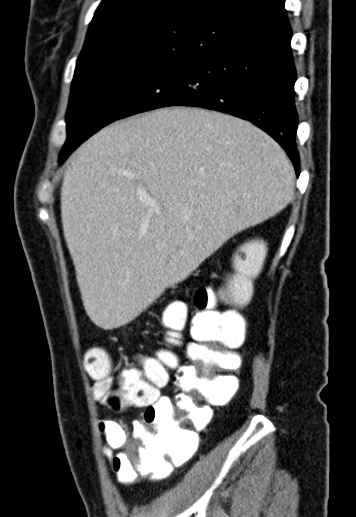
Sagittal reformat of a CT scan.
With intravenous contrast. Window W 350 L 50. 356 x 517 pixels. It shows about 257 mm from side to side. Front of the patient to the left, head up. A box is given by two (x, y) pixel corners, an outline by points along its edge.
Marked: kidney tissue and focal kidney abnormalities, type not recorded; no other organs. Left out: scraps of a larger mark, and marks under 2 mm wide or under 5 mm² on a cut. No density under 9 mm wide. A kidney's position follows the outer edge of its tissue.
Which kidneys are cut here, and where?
Right kidney (223, 238)-(269, 309).
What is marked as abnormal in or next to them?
- 6 mm lesion of the right kidney, at (237, 251)-(247, 260).